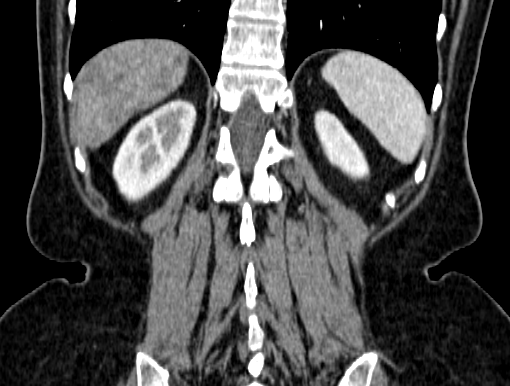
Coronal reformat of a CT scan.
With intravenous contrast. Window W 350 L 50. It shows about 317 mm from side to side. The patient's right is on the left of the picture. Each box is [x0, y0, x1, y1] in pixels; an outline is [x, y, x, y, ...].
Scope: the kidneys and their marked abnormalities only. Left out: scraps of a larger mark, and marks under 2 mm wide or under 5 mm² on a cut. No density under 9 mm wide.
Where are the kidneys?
Right kidney [110, 99, 198, 202]. The left renal parenchyma is at [314, 109, 370, 178].
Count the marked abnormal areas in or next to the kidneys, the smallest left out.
None.
No abnormality is recorded in either kidney on this cut.